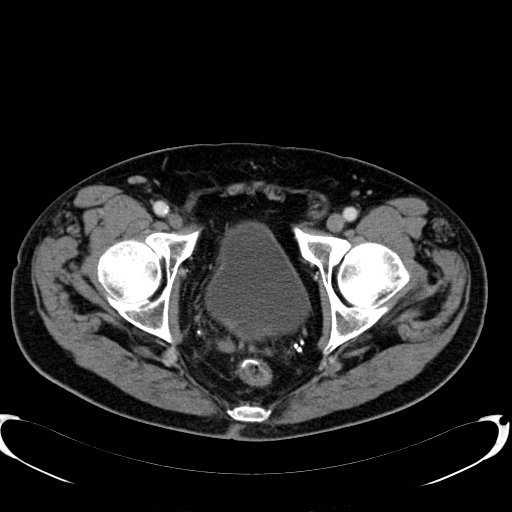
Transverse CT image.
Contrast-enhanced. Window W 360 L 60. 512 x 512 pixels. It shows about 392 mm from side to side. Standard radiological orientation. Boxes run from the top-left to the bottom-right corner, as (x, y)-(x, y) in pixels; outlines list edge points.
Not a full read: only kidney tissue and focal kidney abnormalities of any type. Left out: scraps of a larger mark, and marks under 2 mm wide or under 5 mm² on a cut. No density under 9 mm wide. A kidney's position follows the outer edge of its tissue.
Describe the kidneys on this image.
No kidney is on this slice, which lies roughly 14 cm below the level of the kidneys.